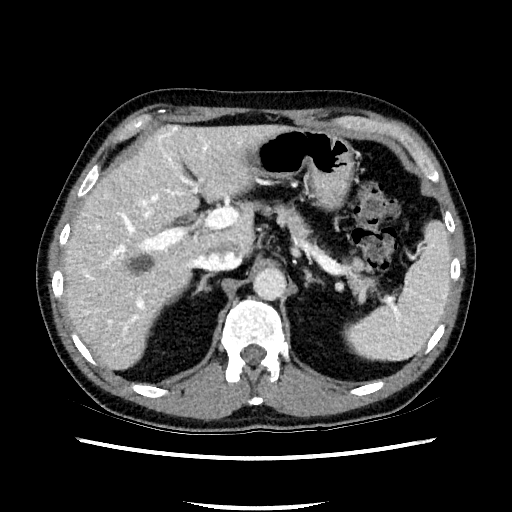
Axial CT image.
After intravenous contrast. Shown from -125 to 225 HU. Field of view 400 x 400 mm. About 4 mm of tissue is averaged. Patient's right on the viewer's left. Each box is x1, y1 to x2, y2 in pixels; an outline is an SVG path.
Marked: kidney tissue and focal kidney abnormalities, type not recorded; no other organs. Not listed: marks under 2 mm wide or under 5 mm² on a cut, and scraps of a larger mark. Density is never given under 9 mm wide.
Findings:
This slice is less than 3 cm above the level of the kidneys and shows no kidney.